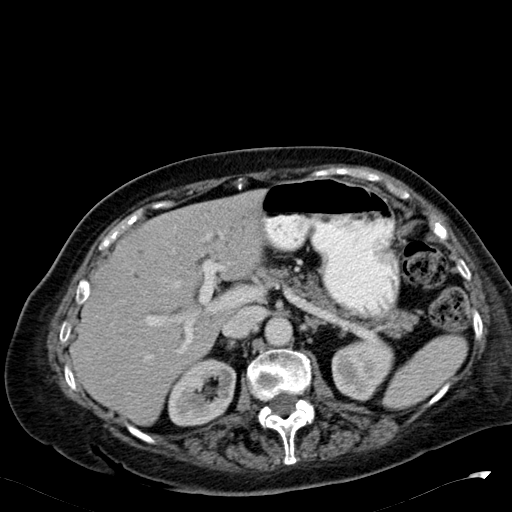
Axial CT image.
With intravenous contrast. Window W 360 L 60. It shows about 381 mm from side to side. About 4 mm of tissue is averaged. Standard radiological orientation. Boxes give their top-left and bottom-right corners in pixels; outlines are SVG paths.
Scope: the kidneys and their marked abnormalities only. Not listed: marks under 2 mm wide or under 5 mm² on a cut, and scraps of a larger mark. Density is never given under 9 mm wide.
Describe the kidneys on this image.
The right renal parenchyma is at x1=166 y1=357 x2=238 y2=429. The left renal parenchyma is at x1=330 y1=340 x2=394 y2=402, cut through its upper pole.
No lesion is recorded in either kidney on this cut.